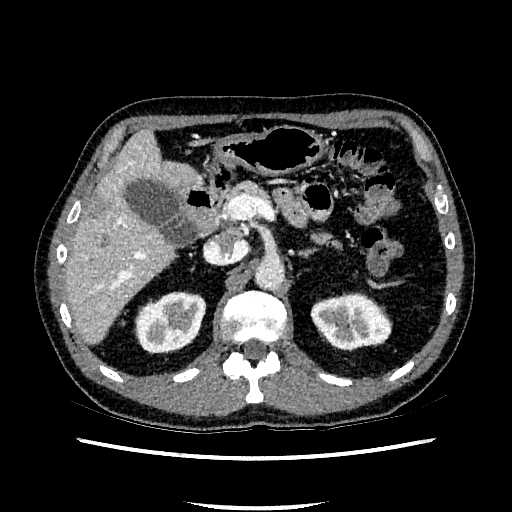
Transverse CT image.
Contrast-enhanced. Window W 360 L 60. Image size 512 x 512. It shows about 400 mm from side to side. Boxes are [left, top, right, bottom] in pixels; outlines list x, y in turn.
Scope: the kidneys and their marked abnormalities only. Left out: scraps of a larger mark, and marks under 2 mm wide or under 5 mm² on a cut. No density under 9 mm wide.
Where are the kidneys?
Right kidney tissue: outline [170, 293, 187, 293, 191, 294, 192, 296, 200, 296, 204, 300, 206, 306, 204, 317, 202, 318, 200, 330, 191, 342, 176, 350, 169, 352, 147, 351, 142, 347, 137, 337, 137, 316, 140, 313, 142, 307, 144, 307, 147, 303, 159, 300, 160, 298, 167, 296], cut through its upper third. Left kidney tissue: outline [352, 293, 364, 294, 365, 296, 374, 300, 378, 303, 379, 306, 383, 308, 385, 313, 392, 321, 392, 329, 390, 330, 390, 334, 383, 343, 358, 347, 353, 350, 337, 348, 329, 342, 328, 339, 320, 332, 315, 325, 314, 321, 312, 320, 311, 310, 317, 302, 327, 300, 328, 298, 345, 296, 346, 294]; the slice crosses its upper third.
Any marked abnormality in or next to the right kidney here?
No. No lesion is recorded in the right kidney on this cut.
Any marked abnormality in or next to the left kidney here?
No. No focal abnormality is marked in the left kidney on this image.